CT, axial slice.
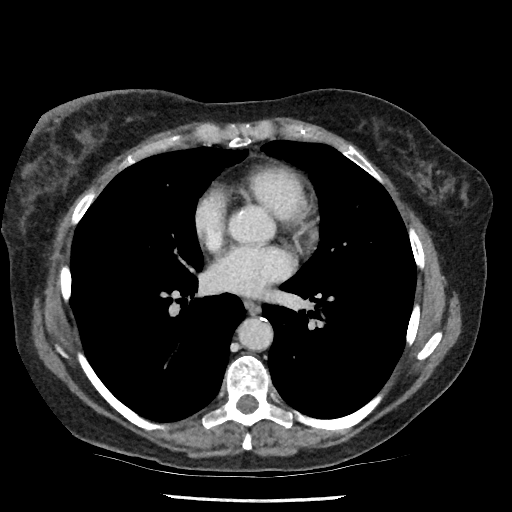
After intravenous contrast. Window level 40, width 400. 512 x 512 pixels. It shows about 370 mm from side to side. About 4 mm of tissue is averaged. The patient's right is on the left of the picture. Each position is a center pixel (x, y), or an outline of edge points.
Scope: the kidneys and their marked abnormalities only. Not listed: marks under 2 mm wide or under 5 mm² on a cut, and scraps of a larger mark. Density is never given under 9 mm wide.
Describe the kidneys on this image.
The slice lies above the level of the kidneys, by roughly 12 cm; no kidney tissue is cut.